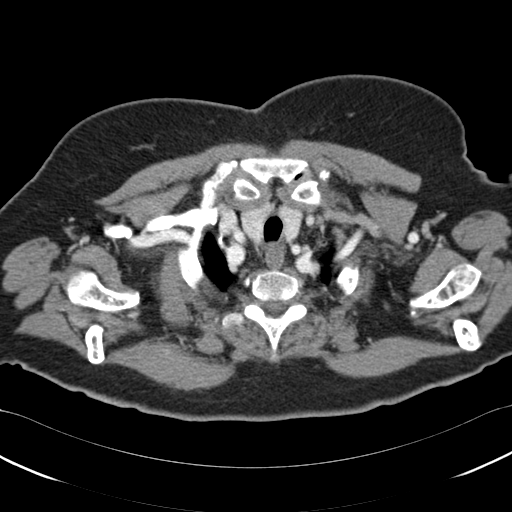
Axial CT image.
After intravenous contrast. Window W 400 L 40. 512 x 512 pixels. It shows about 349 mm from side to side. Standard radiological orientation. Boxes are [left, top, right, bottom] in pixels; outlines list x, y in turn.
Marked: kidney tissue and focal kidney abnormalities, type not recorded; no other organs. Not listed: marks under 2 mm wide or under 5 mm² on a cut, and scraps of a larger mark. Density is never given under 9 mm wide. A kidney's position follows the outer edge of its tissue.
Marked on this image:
The slice lies above the level of the kidneys, by roughly 21 cm; no kidney tissue is cut.